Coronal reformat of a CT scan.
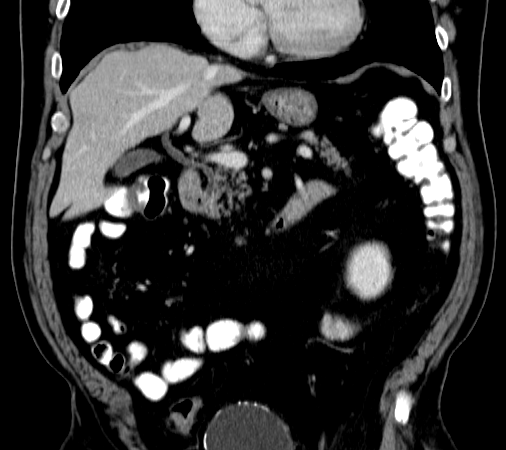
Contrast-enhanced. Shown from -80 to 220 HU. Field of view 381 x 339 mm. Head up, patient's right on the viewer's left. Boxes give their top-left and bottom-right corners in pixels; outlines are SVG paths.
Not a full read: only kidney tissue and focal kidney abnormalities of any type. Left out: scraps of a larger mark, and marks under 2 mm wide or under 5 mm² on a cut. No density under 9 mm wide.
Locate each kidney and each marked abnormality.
No right kidney on this image. Left kidney x1=345 y1=241 x2=394 y2=301.
No focal lesion is recorded in the left kidney on this cut.